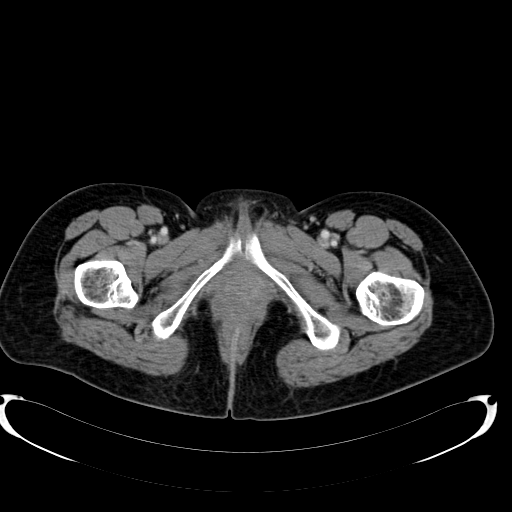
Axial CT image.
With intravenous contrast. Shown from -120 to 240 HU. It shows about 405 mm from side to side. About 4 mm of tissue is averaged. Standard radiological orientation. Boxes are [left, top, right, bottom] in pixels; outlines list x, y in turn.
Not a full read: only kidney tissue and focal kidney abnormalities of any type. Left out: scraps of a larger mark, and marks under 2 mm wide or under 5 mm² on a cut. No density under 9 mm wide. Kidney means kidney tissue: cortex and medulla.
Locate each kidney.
The slice lies below the level of the kidney, by roughly 23 cm; no kidney tissue is cut.
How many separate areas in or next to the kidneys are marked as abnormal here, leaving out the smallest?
None.